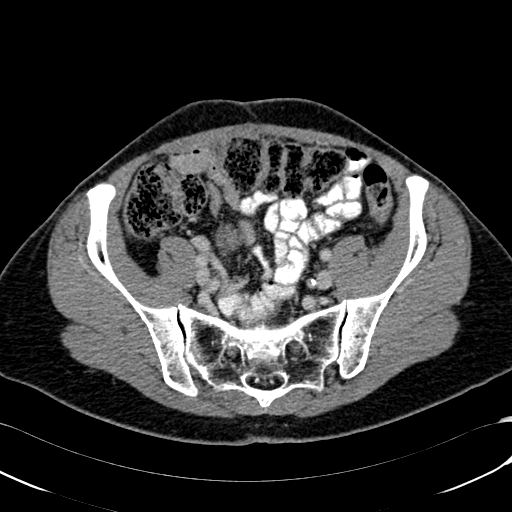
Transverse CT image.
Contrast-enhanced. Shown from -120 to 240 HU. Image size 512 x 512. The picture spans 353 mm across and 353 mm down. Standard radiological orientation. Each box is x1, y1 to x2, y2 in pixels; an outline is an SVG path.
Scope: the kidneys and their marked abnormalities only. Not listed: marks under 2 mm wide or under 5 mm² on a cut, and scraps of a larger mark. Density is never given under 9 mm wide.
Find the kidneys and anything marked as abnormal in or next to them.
This slice is roughly 8 cm below the level of the kidneys and shows no kidney.